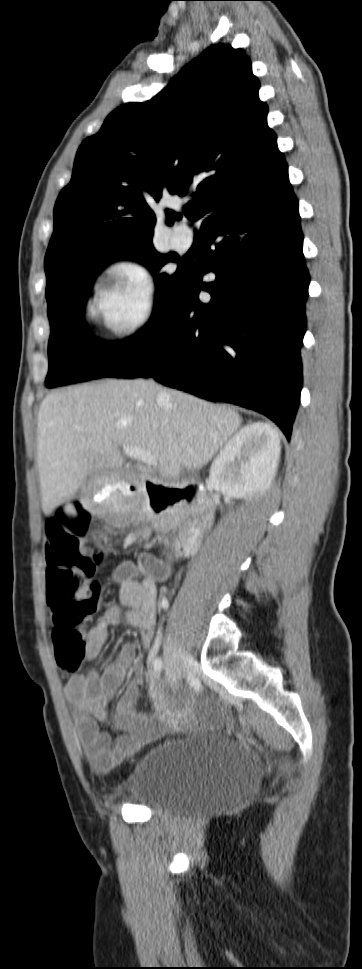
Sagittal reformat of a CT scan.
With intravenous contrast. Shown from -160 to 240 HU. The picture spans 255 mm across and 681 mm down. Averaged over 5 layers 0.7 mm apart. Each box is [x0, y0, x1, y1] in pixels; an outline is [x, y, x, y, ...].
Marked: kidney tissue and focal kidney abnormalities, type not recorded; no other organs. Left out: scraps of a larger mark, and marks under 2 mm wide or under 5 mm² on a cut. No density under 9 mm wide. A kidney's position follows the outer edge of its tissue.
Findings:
Right kidney [207, 419, 282, 499].